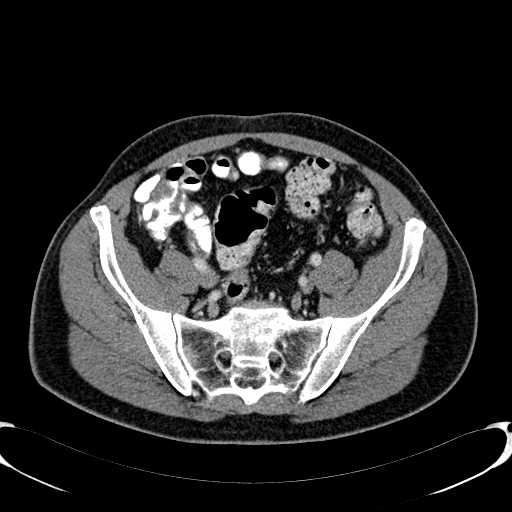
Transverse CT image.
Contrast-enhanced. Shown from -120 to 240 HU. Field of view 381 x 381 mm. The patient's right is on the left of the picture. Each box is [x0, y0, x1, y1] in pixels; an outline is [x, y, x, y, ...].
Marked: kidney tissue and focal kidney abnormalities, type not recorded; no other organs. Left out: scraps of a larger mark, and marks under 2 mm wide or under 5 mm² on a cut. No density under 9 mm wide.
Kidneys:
This slice is about 11 cm below the level of the kidneys and shows no kidney.